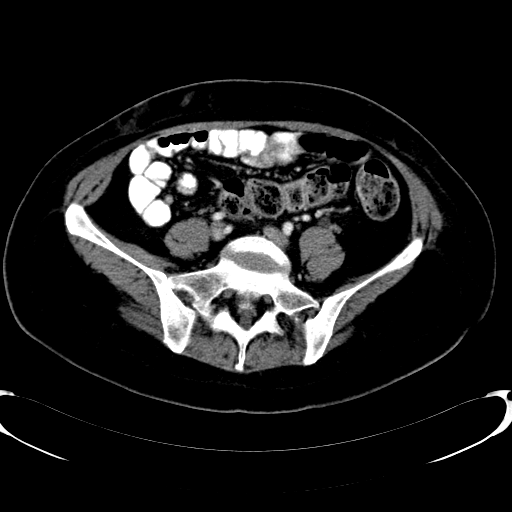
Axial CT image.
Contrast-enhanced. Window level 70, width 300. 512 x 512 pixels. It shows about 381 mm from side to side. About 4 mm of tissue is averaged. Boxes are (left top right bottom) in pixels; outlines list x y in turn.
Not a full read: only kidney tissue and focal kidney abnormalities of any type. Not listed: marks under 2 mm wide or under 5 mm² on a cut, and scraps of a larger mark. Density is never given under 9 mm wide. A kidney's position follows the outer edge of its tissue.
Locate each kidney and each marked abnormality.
This slice is roughly 5 cm below the level of the kidneys and shows no kidney.